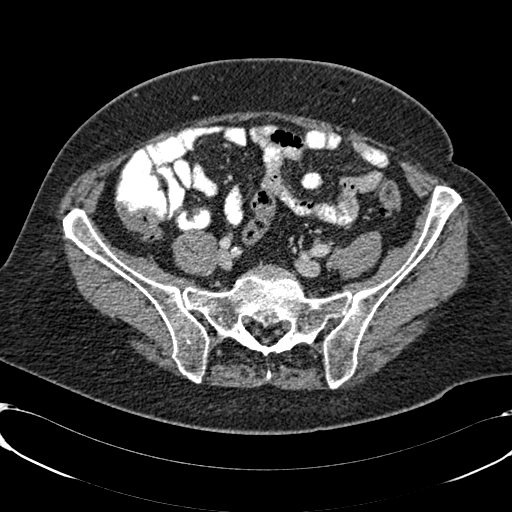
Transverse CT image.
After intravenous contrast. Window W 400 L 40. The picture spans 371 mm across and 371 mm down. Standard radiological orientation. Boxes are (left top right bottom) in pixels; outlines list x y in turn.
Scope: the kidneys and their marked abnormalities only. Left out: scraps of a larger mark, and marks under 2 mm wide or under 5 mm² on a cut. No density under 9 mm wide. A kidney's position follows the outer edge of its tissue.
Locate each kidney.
The slice lies below the level of the kidneys, by roughly 6 cm; no kidney tissue is cut.
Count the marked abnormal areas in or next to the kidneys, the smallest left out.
None.